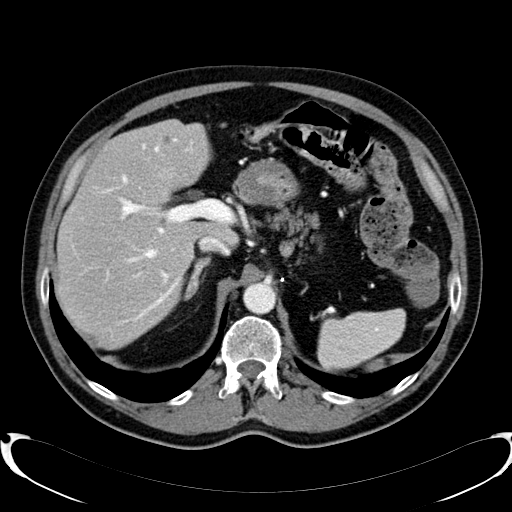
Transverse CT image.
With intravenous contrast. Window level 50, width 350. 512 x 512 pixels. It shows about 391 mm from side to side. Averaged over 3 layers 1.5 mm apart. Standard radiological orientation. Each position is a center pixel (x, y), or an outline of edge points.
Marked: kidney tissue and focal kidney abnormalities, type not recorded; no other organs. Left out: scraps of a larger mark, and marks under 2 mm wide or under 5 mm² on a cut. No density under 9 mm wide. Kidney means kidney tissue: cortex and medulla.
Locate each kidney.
No kidney is on this slice, which lies less than 3 cm above the level of the kidney.
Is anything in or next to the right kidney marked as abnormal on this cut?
No.
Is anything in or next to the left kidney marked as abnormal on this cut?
No.